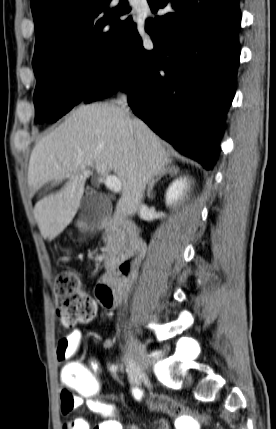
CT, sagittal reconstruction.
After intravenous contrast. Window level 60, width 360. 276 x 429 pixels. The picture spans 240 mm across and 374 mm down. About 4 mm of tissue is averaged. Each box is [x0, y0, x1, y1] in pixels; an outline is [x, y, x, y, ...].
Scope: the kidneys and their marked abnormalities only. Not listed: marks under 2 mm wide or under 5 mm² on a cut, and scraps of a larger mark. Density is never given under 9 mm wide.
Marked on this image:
Right kidney [164, 174, 194, 209].
No focal lesion is recorded in the right kidney on this cut.